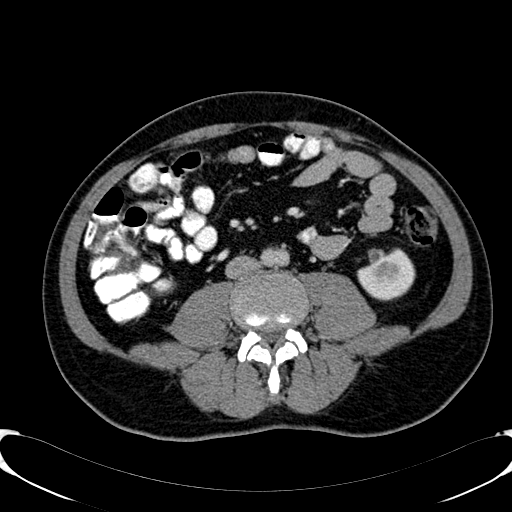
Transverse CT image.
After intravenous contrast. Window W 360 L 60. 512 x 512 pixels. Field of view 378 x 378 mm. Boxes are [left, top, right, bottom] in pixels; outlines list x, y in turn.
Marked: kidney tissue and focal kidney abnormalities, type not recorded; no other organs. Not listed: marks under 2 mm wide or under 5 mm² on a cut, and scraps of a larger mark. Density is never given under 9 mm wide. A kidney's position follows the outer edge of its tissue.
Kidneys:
No right kidney on this image. The left renal parenchyma is at [356, 247, 416, 303], cut through its lower pole.
7 x 6 mm lesion of the left kidney, anteromedial part, at [371, 251, 381, 262].